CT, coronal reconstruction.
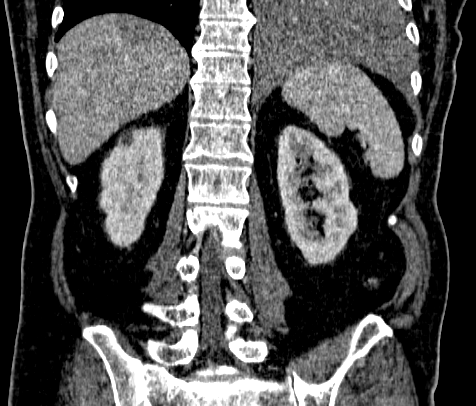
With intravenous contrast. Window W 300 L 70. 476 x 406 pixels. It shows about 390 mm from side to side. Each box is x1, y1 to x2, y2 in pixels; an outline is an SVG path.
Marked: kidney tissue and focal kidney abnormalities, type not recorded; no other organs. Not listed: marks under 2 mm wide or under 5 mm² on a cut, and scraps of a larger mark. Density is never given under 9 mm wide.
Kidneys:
Right kidney tissue: outline M151 128H157L162 139V156L164 161L163 181L160 184L156 199L153 202L151 210L148 212L145 225L143 226L140 236L138 237L135 243L130 247H119L110 239L106 229L107 215L101 207V194L103 189V164L109 156V154L117 147V138L121 143L125 146H130L134 141L133 137L129 130H149Z. Left kidney x1=275 y1=122 x2=360 y2=267.
- The right kidney has an abnormality of 14 x 13 mm, lateral upper pole, at x1=116 y1=129 x2=135 y2=147; mean about 5 HU, near water density, lower than the kidney tissue beside it (about 125 HU).